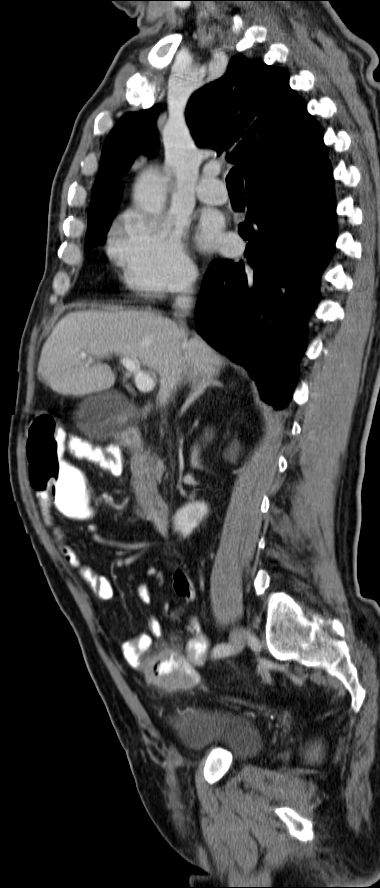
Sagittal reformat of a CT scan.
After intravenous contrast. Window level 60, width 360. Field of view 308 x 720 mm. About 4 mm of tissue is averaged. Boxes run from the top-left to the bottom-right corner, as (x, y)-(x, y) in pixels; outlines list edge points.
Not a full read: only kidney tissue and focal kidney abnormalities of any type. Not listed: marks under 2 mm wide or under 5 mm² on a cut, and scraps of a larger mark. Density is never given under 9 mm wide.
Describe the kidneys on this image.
Right kidney tissue: in two parts, outline (197, 501) (203, 503) (207, 507) (207, 512) (193, 531) (189, 535) (182, 536) (175, 530) (174, 525) (175, 514) (181, 507) (185, 505) (189, 505) and (190, 436)-(205, 466).
12 mm lesion of the right kidney, upper third, at (202, 427)-(215, 443). The right kidney has a lesion of 18 mm, upper third, at (223, 439)-(242, 463); on this cut it lies apart from the kidney tissue, which it reaches on other slices; about 10 HU inside, close to water in density.